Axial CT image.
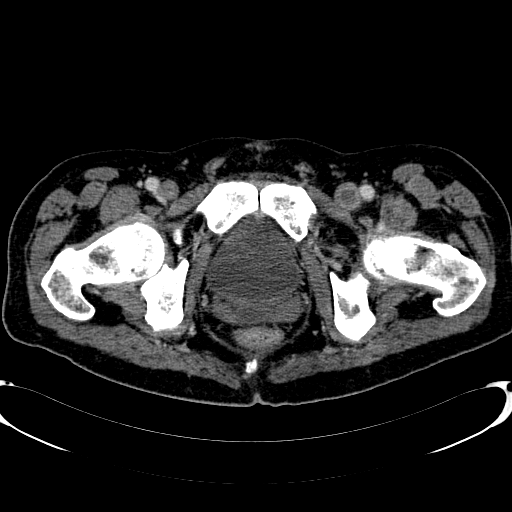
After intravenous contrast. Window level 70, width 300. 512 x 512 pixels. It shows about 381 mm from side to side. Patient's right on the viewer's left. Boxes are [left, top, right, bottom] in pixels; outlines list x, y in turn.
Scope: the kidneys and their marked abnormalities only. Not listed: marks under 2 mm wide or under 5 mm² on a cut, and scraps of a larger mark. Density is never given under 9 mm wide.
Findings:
No kidney is on this slice, which lies roughly 21 cm below the level of the kidneys.